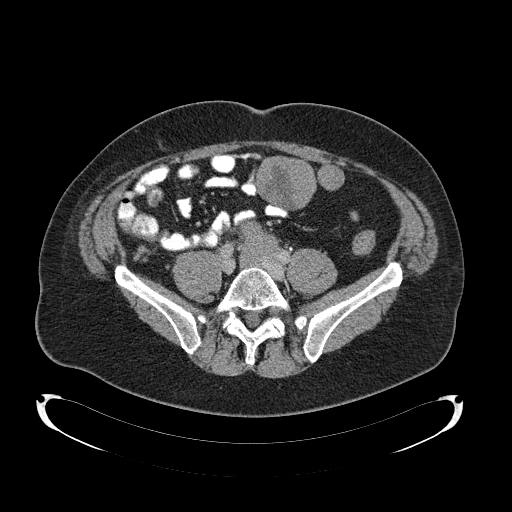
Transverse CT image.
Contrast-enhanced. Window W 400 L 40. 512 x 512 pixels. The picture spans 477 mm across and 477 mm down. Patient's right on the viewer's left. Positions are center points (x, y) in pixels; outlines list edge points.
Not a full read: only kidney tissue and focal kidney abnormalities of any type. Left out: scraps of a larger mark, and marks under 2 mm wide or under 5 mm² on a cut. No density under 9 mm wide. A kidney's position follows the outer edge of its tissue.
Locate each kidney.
This slice is roughly 7 cm below the level of the kidneys and shows no kidney.
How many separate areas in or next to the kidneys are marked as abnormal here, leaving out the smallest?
None.